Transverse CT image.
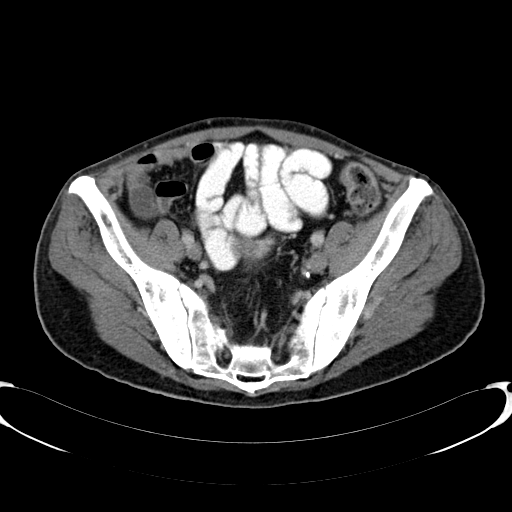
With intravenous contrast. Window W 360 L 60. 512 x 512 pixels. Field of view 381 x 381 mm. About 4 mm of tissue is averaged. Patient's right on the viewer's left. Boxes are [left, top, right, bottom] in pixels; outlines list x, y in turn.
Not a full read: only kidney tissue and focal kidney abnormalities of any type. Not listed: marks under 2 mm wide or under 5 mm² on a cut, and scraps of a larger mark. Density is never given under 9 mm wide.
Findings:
No kidney is on this slice, which lies roughly 12 cm below the level of the kidneys.